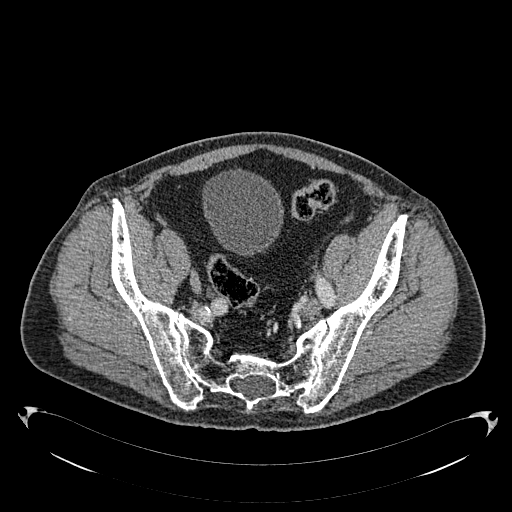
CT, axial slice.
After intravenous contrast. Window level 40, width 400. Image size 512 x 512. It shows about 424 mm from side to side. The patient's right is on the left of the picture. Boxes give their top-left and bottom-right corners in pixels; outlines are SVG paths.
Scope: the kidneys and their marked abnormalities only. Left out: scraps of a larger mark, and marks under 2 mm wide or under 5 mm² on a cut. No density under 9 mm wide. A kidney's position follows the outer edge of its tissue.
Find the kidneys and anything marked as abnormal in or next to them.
This slice is roughly 10 cm below the level of the kidney and shows no kidney.